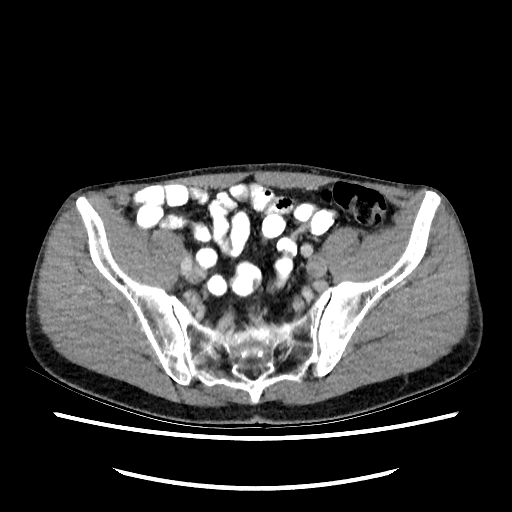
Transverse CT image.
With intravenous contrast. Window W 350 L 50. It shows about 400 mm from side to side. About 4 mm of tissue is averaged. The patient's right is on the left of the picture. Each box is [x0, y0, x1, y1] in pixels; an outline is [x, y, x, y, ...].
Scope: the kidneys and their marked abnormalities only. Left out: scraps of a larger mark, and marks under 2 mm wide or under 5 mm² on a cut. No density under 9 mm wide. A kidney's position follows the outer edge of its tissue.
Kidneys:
No kidney is on this slice, which lies roughly 12 cm below the level of the kidneys.